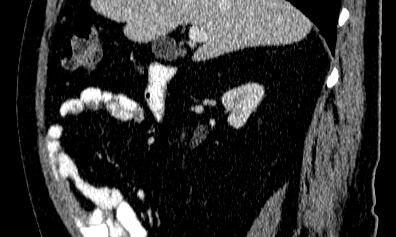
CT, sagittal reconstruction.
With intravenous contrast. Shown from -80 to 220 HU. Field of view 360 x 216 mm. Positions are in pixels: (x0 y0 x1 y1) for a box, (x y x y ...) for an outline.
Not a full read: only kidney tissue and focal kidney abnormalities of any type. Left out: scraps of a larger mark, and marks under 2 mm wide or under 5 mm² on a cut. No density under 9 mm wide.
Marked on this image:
Right kidney tissue: outline (251 82 258 82 262 84 262 86 265 88 265 92 262 100 258 103 256 109 251 113 247 122 239 129 236 129 227 122 229 113 222 105 222 97 229 89 233 87 239 87 243 84 249 84).
No abnormality is recorded in the right kidney on this cut.